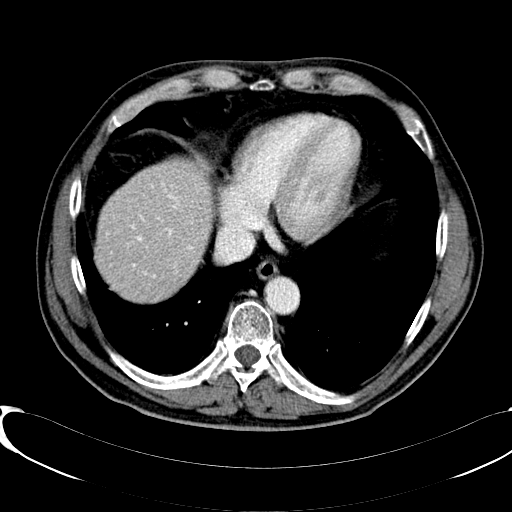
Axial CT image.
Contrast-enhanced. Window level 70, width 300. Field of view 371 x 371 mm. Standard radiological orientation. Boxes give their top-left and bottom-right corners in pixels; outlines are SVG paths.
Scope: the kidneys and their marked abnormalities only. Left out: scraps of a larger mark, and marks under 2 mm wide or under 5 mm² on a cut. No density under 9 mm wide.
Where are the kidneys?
This slice is roughly 7 cm above the level of the kidneys and shows no kidney.
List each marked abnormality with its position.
None.